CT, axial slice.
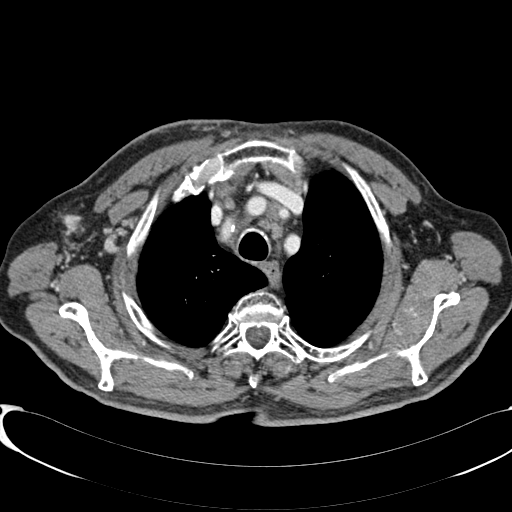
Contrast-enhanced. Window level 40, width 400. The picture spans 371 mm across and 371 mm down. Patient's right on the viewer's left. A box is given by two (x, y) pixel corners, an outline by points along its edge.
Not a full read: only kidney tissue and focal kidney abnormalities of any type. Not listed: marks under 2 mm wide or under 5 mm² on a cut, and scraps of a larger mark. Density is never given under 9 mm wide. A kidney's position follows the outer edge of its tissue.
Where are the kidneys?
The slice lies above the level of the kidneys, by roughly 21 cm; no kidney tissue is cut.
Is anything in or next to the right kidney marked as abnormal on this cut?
No.
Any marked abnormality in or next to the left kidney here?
No.